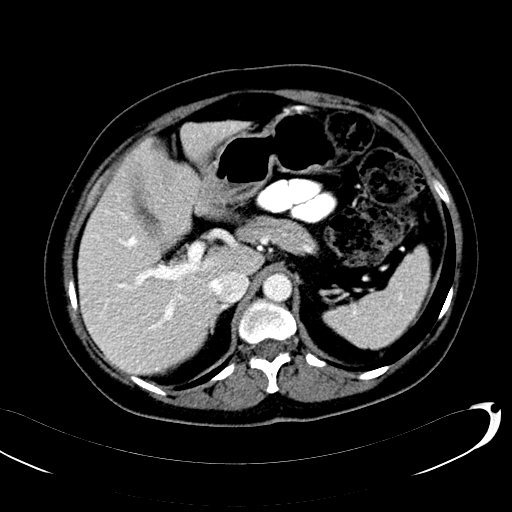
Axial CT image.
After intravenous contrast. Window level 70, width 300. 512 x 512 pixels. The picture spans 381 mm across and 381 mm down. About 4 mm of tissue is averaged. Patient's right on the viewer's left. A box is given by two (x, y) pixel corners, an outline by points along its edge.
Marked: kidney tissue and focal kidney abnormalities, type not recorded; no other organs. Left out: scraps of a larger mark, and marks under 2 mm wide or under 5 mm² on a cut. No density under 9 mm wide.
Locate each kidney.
The slice lies above the level of the kidneys, by less than 3 cm; no kidney tissue is cut.
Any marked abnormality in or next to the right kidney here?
No.
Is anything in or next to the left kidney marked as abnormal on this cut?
No.